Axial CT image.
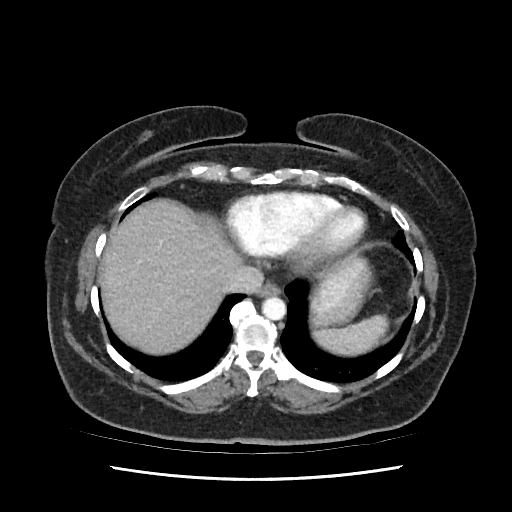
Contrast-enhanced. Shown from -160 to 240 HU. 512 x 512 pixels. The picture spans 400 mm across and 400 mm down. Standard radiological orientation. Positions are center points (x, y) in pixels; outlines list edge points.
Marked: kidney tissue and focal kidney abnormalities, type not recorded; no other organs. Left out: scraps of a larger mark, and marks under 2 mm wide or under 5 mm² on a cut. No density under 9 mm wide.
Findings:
The slice lies above the level of the kidneys, by roughly 5 cm; no kidney tissue is cut.